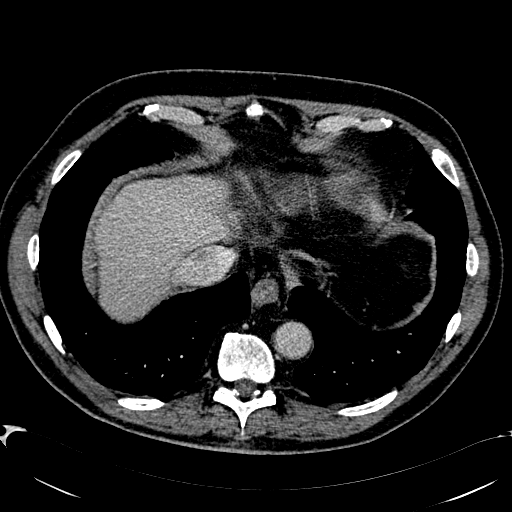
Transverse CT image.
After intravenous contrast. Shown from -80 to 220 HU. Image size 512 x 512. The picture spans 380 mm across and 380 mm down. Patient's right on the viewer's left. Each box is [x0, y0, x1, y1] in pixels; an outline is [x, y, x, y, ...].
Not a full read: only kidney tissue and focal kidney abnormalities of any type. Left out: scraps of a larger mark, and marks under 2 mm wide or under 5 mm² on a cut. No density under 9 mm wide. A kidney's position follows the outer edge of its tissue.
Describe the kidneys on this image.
The slice lies above the level of the kidney, by roughly 6 cm; no kidney tissue is cut.